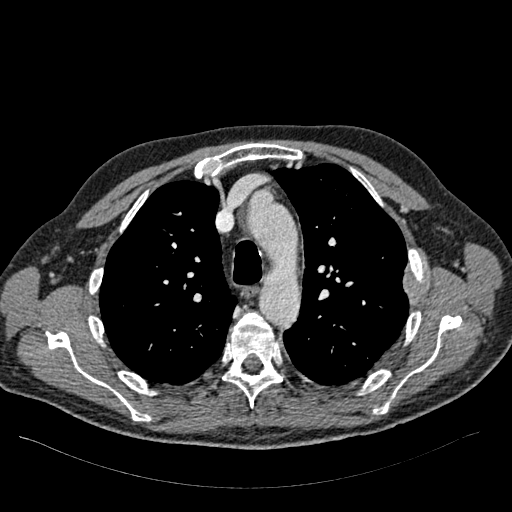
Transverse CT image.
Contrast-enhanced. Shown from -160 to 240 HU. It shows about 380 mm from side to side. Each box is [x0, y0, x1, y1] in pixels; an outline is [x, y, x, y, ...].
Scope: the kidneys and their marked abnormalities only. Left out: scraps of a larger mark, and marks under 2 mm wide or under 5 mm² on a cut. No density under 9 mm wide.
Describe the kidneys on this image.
No kidney is on this slice, which lies about 20 cm above the level of the kidneys.